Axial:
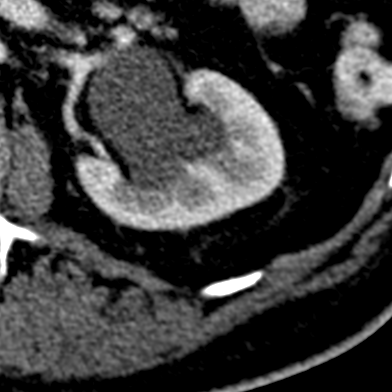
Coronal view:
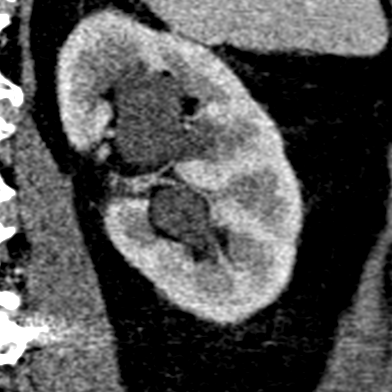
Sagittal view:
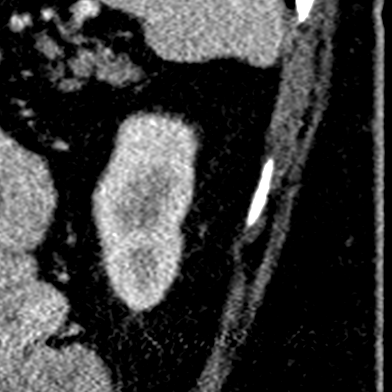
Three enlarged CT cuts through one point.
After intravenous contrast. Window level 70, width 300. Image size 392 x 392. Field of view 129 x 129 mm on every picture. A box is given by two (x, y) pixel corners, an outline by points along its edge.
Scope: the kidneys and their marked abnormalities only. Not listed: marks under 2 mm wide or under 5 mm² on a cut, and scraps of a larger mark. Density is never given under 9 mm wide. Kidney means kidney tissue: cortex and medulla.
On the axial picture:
Left kidney tissue: outline (194, 70) (221, 72) (220, 74) (222, 76) (233, 81) (240, 88) (245, 90) (266, 111) (267, 115) (274, 121) (278, 135) (281, 138) (283, 147) (283, 180) (266, 197) (254, 202) (249, 207) (243, 207) (222, 218) (209, 223) (199, 224) (195, 227) (143, 228) (121, 223) (111, 218) (91, 201) (81, 183) (77, 171) (77, 163) (81, 159) (100, 155) (105, 160) (114, 164) (128, 181) (147, 183) (169, 174) (176, 164) (180, 162) (191, 161) (196, 156) (208, 154) (219, 143) (220, 135) (218, 128) (207, 115) (194, 104) (187, 94) (190, 72); the slice crosses its middle third.
No focal abnormality is marked in the left kidney on this image.
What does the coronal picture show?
Left kidney tissue: outline (105, 10) (115, 10) (125, 15) (132, 16) (155, 30) (172, 32) (178, 36) (191, 39) (198, 44) (208, 47) (242, 82) (280, 133) (283, 151) (294, 175) (303, 205) (303, 222) (298, 233) (294, 267) (286, 286) (278, 297) (259, 312) (239, 323) (215, 323) (192, 314) (176, 305) (166, 298) (150, 280) (121, 254) (109, 236) (106, 216) (109, 201) (113, 192) (116, 190) (135, 196) (145, 205) (153, 229) (160, 238) (195, 255) (201, 257) (216, 251) (226, 237) (212, 218) (211, 203) (207, 196) (202, 191) (187, 184) (185, 180) (185, 174) (182, 168) (183, 164) (205, 156) (206, 153) (201, 146) (198, 135) (198, 106) (171, 77) (144, 67) (131, 68) (123, 75) (106, 93) (111, 122) (106, 141) (99, 151) (81, 148) (65, 127) (60, 114) (60, 101) (57, 86) (61, 50) (71, 33) (83, 19).
The left kidney shows no marked lesion here.
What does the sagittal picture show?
Left kidney tissue: outline (141, 117) (167, 117) (181, 122) (189, 133) (196, 156) (194, 166) (194, 188) (190, 209) (185, 220) (182, 234) (182, 258) (180, 266) (162, 300) (154, 307) (144, 312) (135, 313) (130, 311) (118, 299) (105, 270) (103, 249) (95, 214) (95, 202) (100, 180) (115, 153) (123, 130) (131, 121).
The left kidney shows no marked lesion here.